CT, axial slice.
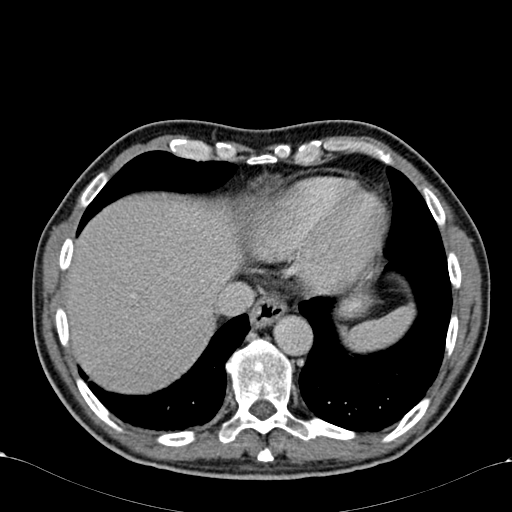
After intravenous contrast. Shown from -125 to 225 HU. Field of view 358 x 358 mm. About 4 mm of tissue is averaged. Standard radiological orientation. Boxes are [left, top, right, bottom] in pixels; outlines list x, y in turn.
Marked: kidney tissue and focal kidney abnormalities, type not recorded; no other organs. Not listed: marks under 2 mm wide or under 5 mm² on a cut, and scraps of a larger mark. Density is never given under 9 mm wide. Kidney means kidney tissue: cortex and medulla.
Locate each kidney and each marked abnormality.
The slice lies above the level of the kidney, by about 6 cm; no kidney tissue is cut.